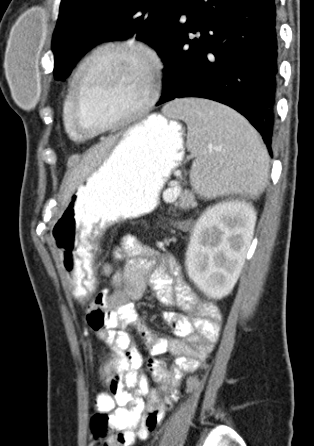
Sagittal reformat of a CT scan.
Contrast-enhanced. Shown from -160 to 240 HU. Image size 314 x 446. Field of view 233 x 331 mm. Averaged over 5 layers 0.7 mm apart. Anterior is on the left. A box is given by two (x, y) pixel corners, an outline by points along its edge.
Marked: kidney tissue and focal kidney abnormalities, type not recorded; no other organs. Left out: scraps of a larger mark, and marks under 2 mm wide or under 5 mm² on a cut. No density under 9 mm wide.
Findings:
Left kidney tissue: (184, 197)-(258, 302).
The left kidney shows no marked lesion here.